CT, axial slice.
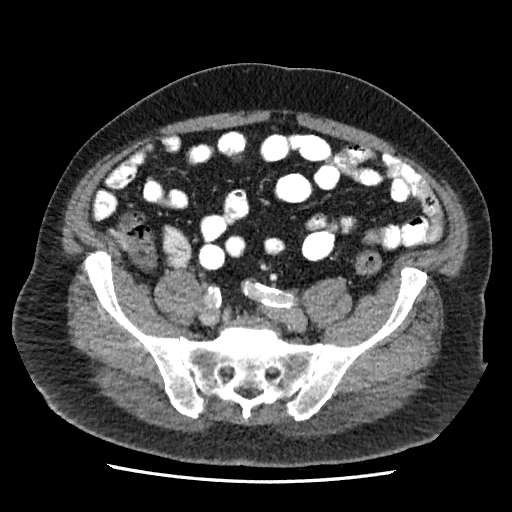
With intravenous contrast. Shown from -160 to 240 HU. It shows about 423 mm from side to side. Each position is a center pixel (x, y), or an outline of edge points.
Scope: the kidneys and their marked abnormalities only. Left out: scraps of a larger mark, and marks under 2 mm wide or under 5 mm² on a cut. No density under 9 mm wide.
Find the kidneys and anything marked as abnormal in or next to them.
No kidney is on this slice, which lies about 5 cm below the level of the kidneys.